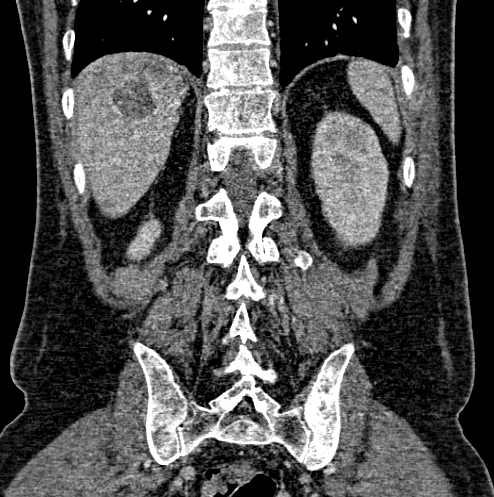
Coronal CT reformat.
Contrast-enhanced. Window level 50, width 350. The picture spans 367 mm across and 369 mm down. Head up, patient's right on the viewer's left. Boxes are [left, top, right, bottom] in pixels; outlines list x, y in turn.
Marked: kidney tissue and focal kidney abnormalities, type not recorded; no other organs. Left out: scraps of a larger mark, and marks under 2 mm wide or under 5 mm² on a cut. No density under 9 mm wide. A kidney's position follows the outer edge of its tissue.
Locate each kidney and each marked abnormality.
Right kidney tissue: outline [148, 223, 157, 223, 161, 227, 156, 242, 153, 245, 152, 248, 150, 249, 144, 259, 136, 260, 132, 257, 127, 256, 126, 252, 128, 247, 135, 240, 136, 235, 138, 232]. Left kidney tissue: outline [339, 111, 347, 113, 349, 115, 365, 121, 368, 124, 375, 133, 381, 154, 388, 167, 388, 183, 385, 190, 384, 206, 378, 220, 378, 233, 373, 240, 366, 244, 341, 244, 336, 239, 334, 228, 325, 218, 321, 206, 319, 191, 316, 187, 314, 176, 310, 169, 311, 152, 318, 135, 318, 130, 321, 127, 325, 116, 328, 113].
[{"finding": "lesion", "kidney": "left", "notes": "seen only at its margin on this cut", "location": "[345, 129, 358, 142]"}]
No focal abnormality is marked in the right kidney on this image.